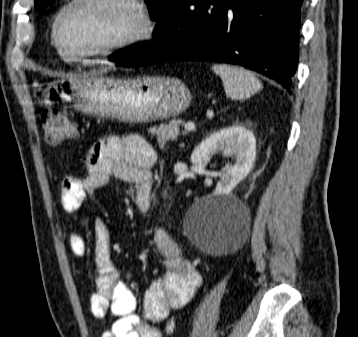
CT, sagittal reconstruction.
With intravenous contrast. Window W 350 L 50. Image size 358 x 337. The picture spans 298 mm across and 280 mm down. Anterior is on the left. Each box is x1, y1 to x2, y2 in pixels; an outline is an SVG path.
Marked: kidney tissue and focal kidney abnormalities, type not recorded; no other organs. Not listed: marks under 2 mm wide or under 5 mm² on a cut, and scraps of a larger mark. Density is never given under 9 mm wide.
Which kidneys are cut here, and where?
Left kidney tissue: x1=189 y1=124 x2=258 y2=197.
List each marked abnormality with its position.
- The left kidney has a focal lesion of 5.9 x 5.4 cm, outline M218 193H224L226 195H234L242 200L249 207L251 216V231L245 245L237 252L227 254L225 256H208L195 247H193L183 236L182 233L184 230V218L187 209L197 197H201L204 195H216Z; about 5 HU inside, near water density, darker than the nearby kidney tissue (about 105 HU).